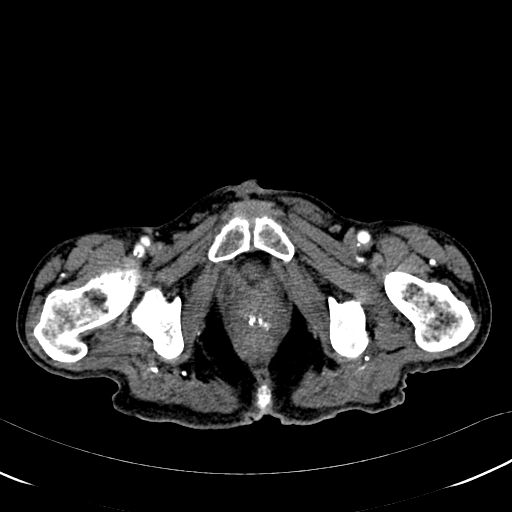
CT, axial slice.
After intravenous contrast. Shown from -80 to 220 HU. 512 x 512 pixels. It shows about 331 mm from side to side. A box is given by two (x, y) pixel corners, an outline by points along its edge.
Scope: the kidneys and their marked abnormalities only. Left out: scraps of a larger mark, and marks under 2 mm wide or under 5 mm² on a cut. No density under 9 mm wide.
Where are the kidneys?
This slice is about 21 cm below the level of the kidneys and shows no kidney.
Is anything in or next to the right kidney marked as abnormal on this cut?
No.
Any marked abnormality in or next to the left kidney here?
No.